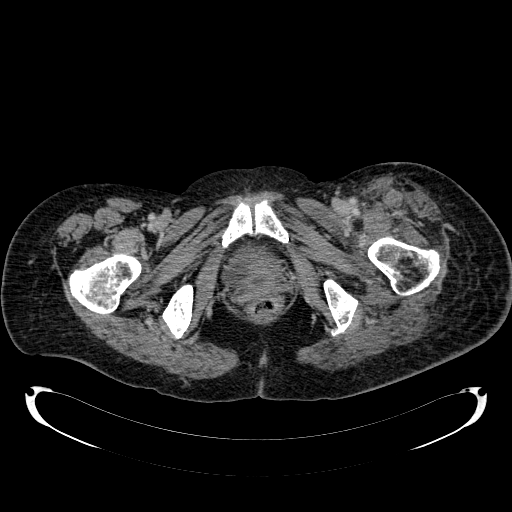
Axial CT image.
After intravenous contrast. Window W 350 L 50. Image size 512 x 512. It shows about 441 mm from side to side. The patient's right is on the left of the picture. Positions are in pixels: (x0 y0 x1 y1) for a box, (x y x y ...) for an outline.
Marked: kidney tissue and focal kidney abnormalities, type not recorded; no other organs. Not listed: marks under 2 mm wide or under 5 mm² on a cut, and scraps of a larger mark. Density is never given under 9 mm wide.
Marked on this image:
No kidney is on this slice, which lies roughly 15 cm below the level of the kidneys.